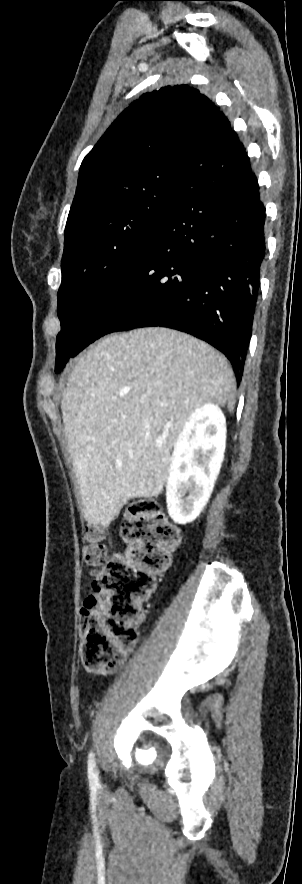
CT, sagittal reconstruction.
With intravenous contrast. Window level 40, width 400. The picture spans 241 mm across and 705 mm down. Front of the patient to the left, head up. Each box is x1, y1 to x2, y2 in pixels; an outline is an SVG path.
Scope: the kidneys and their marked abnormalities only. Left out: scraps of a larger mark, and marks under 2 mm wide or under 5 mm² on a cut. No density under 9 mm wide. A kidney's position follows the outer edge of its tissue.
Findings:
Right kidney tissue: x1=165 y1=403 x2=228 y2=526.
The right kidney shows no marked focal lesion here.